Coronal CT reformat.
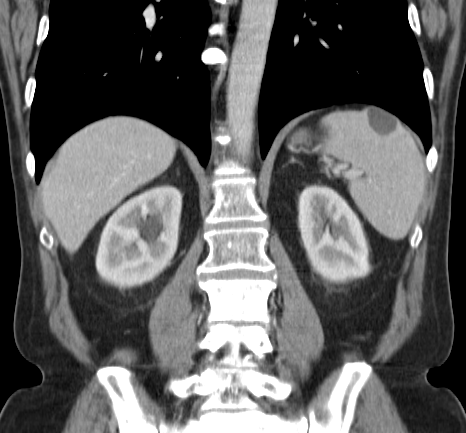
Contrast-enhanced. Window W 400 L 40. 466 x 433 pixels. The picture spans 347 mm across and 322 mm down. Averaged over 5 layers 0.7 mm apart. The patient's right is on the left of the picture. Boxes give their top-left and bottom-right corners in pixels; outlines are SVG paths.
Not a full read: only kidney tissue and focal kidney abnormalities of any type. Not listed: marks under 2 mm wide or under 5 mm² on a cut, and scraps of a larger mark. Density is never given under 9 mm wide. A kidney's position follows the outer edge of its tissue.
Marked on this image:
Right kidney tissue: outline M159 185L174 186L180 192L182 198L180 232L177 247L171 262L162 272L152 280L139 286L120 288L105 281L100 276L96 268L95 260L99 248L100 238L108 220L116 210L130 199Z. Left kidney tissue: outline M308 185H325L334 190L356 214L363 228L369 246L370 270L364 277L354 280H348L346 282H329L322 278L311 265L306 250L302 244L301 234L298 225L299 199L303 190Z.
No focal abnormality is marked in either kidney on this image.